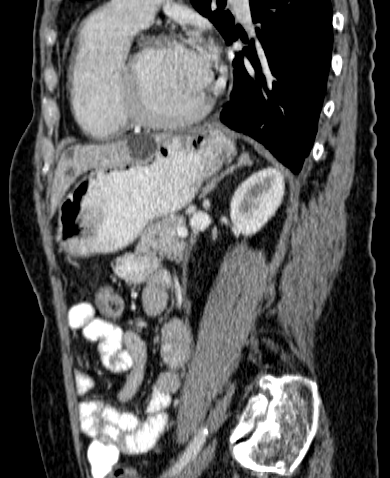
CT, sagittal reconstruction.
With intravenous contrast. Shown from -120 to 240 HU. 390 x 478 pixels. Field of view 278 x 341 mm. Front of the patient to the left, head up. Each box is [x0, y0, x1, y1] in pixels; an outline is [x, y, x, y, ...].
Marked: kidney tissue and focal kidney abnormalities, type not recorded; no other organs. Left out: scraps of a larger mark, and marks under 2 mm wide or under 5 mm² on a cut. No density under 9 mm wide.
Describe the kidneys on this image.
Left kidney tissue: [228, 164, 287, 242].
No focal abnormality is marked in the left kidney on this image.